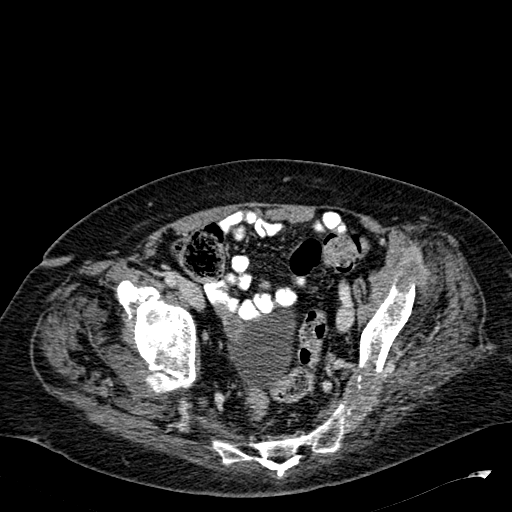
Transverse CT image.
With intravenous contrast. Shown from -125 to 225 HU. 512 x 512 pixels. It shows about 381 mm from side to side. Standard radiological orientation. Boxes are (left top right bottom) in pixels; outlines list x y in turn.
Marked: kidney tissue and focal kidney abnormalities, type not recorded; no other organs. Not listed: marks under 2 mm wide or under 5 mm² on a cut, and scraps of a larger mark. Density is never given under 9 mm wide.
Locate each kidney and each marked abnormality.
This slice is about 10 cm below the level of the kidneys and shows no kidney.